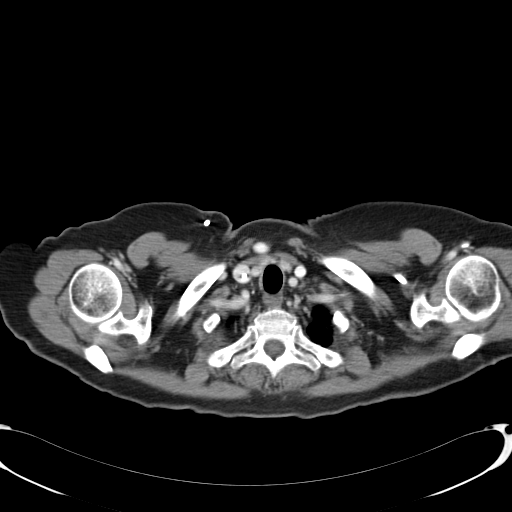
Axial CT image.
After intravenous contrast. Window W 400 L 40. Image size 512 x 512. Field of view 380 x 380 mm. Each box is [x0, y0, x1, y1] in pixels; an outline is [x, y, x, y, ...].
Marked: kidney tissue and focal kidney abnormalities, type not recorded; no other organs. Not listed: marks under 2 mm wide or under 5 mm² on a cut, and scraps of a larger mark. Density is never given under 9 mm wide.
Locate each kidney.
The slice lies above the level of the kidneys, by roughly 25 cm; no kidney tissue is cut.
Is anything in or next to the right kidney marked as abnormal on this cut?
No.
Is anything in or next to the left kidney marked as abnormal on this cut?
No.